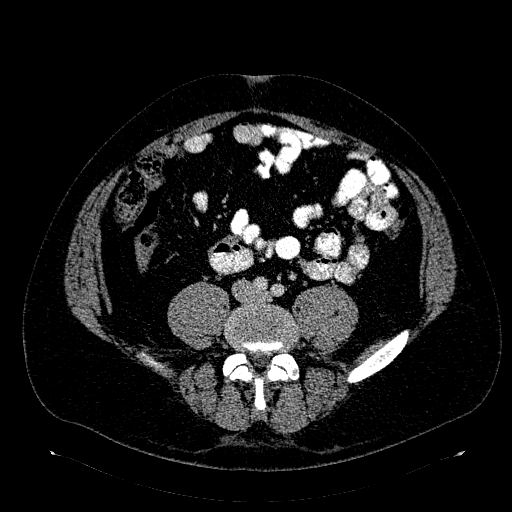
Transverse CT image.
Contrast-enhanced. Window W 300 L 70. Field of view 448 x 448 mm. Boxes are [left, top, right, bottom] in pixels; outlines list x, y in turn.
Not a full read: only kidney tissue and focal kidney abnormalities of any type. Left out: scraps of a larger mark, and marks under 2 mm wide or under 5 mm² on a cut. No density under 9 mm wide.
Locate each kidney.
No kidney is on this slice, which lies roughly 5 cm below the level of the kidneys.
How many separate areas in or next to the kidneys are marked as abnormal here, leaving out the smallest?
None.